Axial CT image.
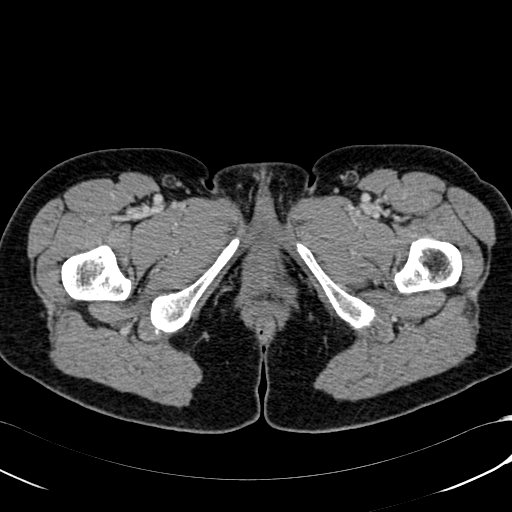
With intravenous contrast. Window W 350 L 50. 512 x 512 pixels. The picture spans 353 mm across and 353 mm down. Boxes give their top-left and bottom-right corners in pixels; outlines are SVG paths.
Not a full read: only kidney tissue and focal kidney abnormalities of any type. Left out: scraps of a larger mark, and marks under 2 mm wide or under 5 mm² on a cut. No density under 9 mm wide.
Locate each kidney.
The slice lies below the level of the kidneys, by about 22 cm; no kidney tissue is cut.
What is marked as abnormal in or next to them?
None.